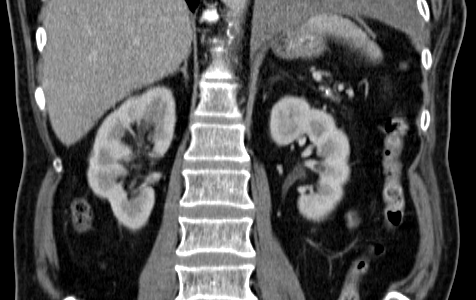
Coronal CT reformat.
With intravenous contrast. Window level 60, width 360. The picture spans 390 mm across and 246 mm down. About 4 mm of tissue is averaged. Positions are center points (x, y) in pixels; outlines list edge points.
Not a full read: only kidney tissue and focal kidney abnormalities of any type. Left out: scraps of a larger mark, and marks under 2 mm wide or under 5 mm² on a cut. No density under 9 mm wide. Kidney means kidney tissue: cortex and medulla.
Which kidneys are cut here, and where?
Right kidney tissue: outline (159, 86) (168, 88) (173, 96) (175, 103) (175, 128) (173, 138) (168, 150) (162, 157) (158, 157) (154, 153) (156, 146) (154, 139) (155, 131) (151, 124) (145, 121) (139, 125) (133, 125) (122, 139) (124, 144) (128, 147) (130, 151) (129, 157) (121, 162) (123, 173) (118, 177) (118, 180) (122, 184) (126, 193) (125, 196) (130, 199) (134, 197) (141, 187) (152, 187) (154, 192) (153, 207) (146, 224) (141, 229) (132, 231) (121, 225) (114, 214) (110, 204) (105, 199) (102, 199) (93, 192) (88, 181) (90, 158) (98, 130) (109, 115) (117, 110) (129, 99) (139, 97) (147, 91). Left kidney tissue: outline (286, 97) (303, 99) (313, 109) (321, 110) (329, 114) (335, 121) (336, 127) (347, 137) (348, 140) (349, 154) (347, 161) (349, 166) (349, 176) (343, 186) (341, 199) (336, 206) (324, 218) (322, 218) (319, 221) (313, 221) (304, 217) (299, 210) (298, 201) (299, 196) (301, 194) (307, 194) (310, 190) (315, 189) (319, 180) (319, 173) (323, 169) (322, 160) (318, 156) (315, 148) (306, 135) (302, 135) (290, 145) (281, 147) (275, 143) (270, 133) (271, 110) (280, 100).
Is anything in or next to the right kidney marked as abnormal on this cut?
Yes. Right renal lesion, at center (161, 136); only its edge is cut here.
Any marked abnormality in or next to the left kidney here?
No. No focal abnormality is marked in the left kidney on this image.